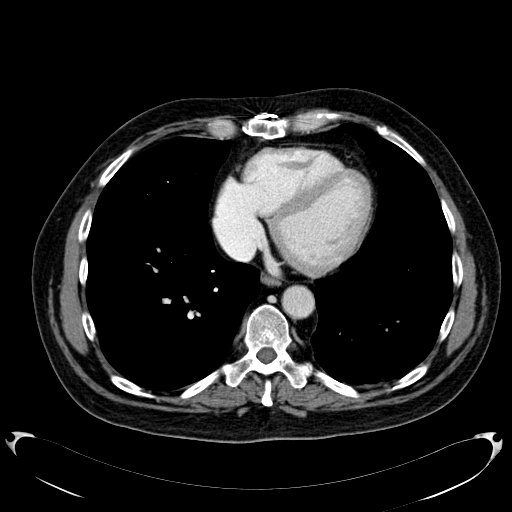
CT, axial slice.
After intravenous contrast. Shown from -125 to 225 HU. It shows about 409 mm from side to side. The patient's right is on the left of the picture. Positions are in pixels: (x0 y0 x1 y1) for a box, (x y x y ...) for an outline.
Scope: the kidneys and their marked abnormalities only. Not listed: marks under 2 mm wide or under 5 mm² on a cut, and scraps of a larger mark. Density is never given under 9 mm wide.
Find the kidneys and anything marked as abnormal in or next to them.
No kidney is on this slice, which lies roughly 6 cm above the level of the kidneys.